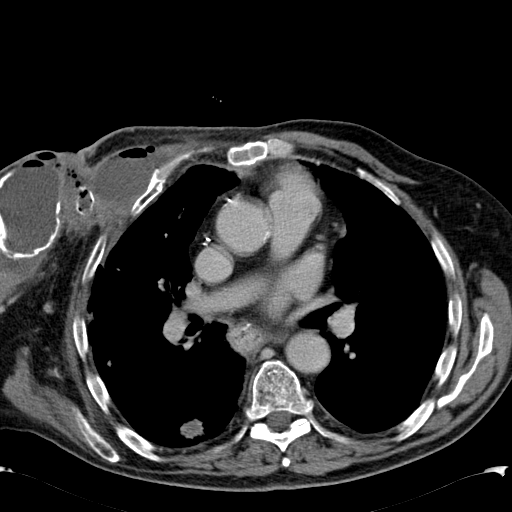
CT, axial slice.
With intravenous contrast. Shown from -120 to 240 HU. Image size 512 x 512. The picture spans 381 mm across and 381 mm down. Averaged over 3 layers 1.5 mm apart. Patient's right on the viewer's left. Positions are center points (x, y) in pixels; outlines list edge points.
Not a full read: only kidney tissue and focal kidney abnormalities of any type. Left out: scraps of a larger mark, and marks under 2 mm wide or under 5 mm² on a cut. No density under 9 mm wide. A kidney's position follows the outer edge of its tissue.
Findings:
The slice lies above the level of the kidneys, by about 14 cm; no kidney tissue is cut.